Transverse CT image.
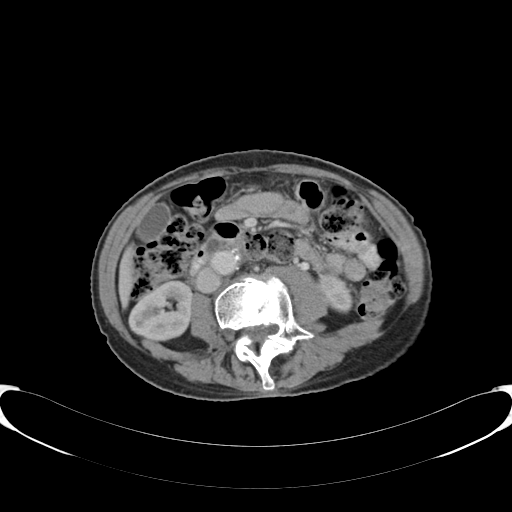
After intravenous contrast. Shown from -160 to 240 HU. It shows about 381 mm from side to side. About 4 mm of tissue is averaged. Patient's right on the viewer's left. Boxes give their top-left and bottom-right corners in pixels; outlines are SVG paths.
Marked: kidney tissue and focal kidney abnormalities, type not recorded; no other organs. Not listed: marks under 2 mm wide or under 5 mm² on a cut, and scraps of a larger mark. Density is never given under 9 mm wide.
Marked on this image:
Right kidney tissue: x1=127 y1=279 x2=194 y2=343. The left renal parenchyma is at x1=316 y1=273 x2=355 y2=315, at the level of its lower third.
Lesion of the right kidney, at x1=135 y1=320 x2=142 y2=327; smaller than 5 mm in this plane.
The left kidney shows no marked lesion here.